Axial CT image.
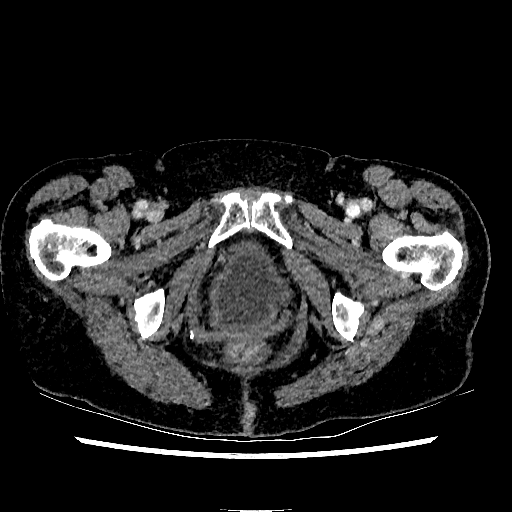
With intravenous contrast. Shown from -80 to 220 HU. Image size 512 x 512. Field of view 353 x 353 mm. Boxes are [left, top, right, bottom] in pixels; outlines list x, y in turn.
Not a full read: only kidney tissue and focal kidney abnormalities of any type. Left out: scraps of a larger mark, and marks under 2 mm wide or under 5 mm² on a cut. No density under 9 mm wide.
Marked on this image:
No kidney is on this slice, which lies about 18 cm below the level of the kidneys.